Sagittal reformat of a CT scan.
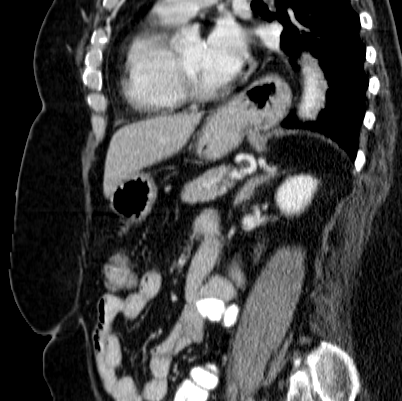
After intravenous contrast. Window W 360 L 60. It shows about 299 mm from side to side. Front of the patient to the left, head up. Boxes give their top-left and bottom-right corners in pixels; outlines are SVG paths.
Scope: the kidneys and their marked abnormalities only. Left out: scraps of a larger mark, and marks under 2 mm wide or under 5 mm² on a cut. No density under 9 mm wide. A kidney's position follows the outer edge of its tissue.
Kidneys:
Left kidney tissue: x1=275 y1=173 x2=319 y2=216.
The left kidney shows no marked focal abnormality here.